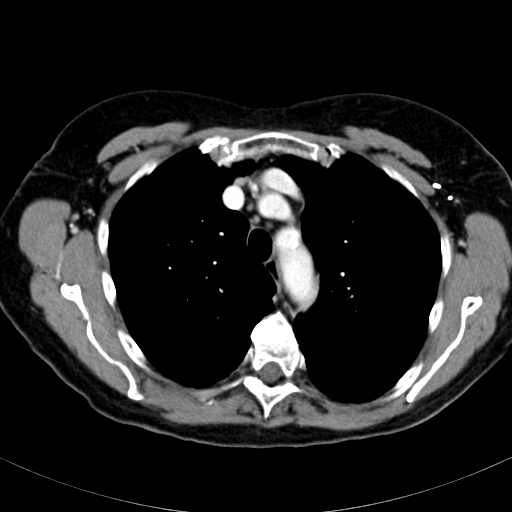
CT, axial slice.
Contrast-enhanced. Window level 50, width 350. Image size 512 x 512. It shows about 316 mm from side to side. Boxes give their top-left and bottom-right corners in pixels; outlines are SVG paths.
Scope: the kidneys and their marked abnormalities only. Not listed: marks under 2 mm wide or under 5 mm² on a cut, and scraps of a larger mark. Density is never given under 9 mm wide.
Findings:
The slice lies above the level of the kidneys, by roughly 13 cm; no kidney tissue is cut.